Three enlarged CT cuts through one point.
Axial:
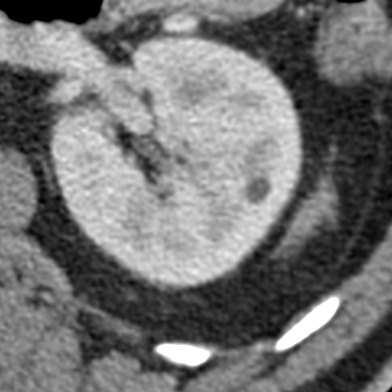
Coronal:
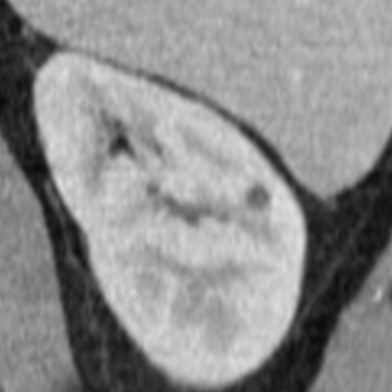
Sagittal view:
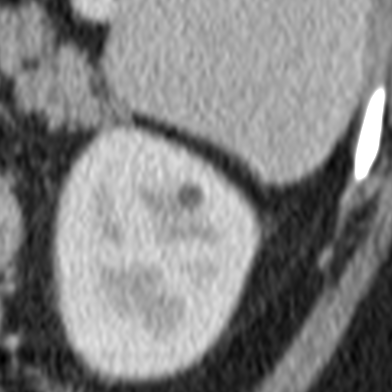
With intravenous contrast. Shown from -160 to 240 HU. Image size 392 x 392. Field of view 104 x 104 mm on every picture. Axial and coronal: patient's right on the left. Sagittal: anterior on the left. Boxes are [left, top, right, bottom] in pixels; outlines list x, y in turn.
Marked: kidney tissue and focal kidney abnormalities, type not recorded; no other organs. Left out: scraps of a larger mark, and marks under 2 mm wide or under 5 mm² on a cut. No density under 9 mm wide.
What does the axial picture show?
Left kidney tissue: outline [187, 38, 195, 41, 217, 41, 220, 44, 237, 48, 240, 54, 260, 61, 270, 68, 271, 75, 282, 86, 286, 87, 290, 94, 293, 110, 296, 113, 296, 124, 300, 132, 300, 170, 289, 200, 280, 206, 274, 215, 270, 228, 237, 268, 207, 281, 198, 281, 195, 287, 161, 287, 158, 281, 152, 281, 129, 271, 120, 259, 113, 258, 103, 249, 93, 245, 79, 225, 70, 219, 66, 202, 60, 193, 56, 166, 53, 162, 53, 121, 57, 113, 68, 109, 77, 115, 88, 116, 102, 123, 114, 135, 115, 146, 128, 156, 134, 168, 155, 183, 159, 183, 165, 174, 174, 180, 178, 177, 194, 177, 198, 173, 193, 170, 196, 157, 192, 150, 186, 146, 183, 121, 181, 119, 165, 119, 155, 112, 150, 95, 138, 86, 131, 69, 135, 48, 142, 47, 149, 41, 184, 41], at the level of its interpolar region.
Focal abnormality of the left kidney, lateral part, 8 by 7 mm, outline [256, 177, 266, 177, 273, 184, 274, 191, 266, 200, 263, 200, 260, 203, 249, 203, 245, 199, 245, 188].
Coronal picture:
Left kidney tissue: outline [56, 53, 73, 53, 80, 58, 89, 59, 96, 64, 105, 64, 111, 69, 121, 70, 156, 86, 164, 87, 181, 97, 191, 99, 221, 119, 258, 150, 275, 174, 290, 189, 300, 208, 306, 234, 304, 266, 293, 322, 271, 356, 260, 368, 251, 370, 244, 379, 224, 387, 197, 387, 188, 382, 175, 380, 167, 371, 154, 364, 111, 311, 92, 270, 85, 235, 74, 214, 66, 208, 60, 197, 50, 158, 45, 151, 40, 135, 36, 109, 37, 72, 41, 65].
The left kidney has a focal abnormality of 7 by 7 mm, lateral interpolar region, outline [256, 183, 264, 184, 273, 196, 271, 203, 263, 208, 258, 208, 256, 206, 248, 205, 246, 203, 245, 197, 248, 190].
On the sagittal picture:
Left kidney tissue: outline [115, 130, 135, 130, 175, 143, 195, 154, 240, 191, 241, 196, 250, 205, 257, 223, 258, 247, 255, 258, 249, 270, 242, 296, 233, 308, 225, 333, 196, 364, 182, 370, 170, 379, 107, 380, 99, 378, 84, 365, 77, 350, 68, 344, 61, 321, 55, 253, 61, 191, 69, 171, 77, 163, 87, 145].
Focal abnormality of the left kidney, posterior part, 7 by 7 mm, outline [188, 182, 197, 183, 203, 190, 201, 201, 199, 205, 194, 209, 190, 209, 185, 206, 180, 205, 177, 202, 177, 196, 181, 185].
Axial [243, 175, 276, 205], coronal [243, 181, 275, 210] and sagittal [175, 180, 205, 211] show the same focal abnormality: left kidney, lateral interpolar region, 8 mm wide, 7 mm deep and 7 mm tall on these cuts.